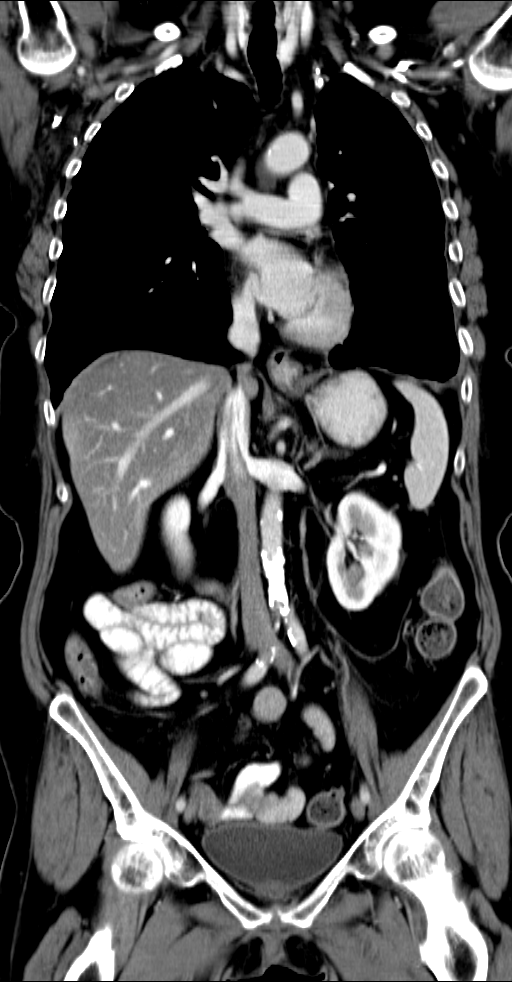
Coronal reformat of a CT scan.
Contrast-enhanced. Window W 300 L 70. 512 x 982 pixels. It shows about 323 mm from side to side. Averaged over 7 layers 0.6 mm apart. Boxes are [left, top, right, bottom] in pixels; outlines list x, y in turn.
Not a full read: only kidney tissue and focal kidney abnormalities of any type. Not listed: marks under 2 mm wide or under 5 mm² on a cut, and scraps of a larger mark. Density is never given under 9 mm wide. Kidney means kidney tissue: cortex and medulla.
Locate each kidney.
Right kidney tissue: [162, 497, 193, 570]. The left renal parenchyma is at [325, 492, 403, 613].
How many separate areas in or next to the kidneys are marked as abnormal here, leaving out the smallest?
None.
No focal lesion is recorded in either kidney on this cut.